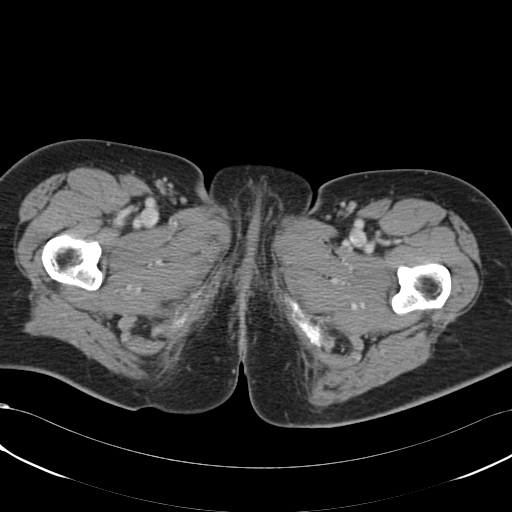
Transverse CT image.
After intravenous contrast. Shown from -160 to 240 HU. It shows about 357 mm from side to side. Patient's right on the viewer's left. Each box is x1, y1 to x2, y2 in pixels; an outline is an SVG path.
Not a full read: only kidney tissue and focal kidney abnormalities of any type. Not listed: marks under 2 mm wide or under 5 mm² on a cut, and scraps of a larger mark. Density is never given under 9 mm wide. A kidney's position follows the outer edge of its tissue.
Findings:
No kidney is on this slice, which lies about 19 cm below the level of the kidneys.